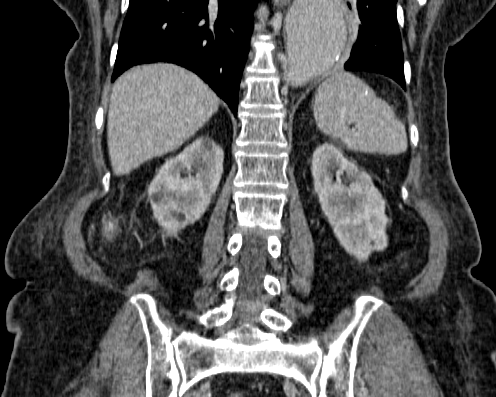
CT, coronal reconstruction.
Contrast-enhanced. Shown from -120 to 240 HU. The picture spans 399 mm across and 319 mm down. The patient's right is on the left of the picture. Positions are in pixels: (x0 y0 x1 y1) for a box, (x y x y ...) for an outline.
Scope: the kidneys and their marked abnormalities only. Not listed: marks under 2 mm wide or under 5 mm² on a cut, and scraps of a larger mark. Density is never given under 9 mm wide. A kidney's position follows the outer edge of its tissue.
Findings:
Right kidney tissue: outline (196 138 201 138 200 148 206 153 208 153 212 149 213 141 221 147 224 153 224 167 222 169 220 183 200 220 192 226 183 227 179 229 177 230 181 232 178 239 164 239 161 230 155 222 155 217 148 200 149 198 154 203 159 203 163 198 164 194 160 190 157 190 148 197 150 183 159 170 159 168 170 157 173 157 182 151). Left kidney (310 140 391 263).
- Focal lesion of the right kidney, at (145 184 151 189); seen only at its margin on this cut.
- Focal lesion of the right kidney, lateral interpolar region, 12 by 10 mm, at (149 189 165 204); average density 10 HU, darker than the nearby kidney tissue (about 95 HU).
- The right kidney has a focal lesion of 13 by 9 mm, at (170 210 187 225); attenuation near 5 HU, lower than the kidney tissue beside it (about 95 HU).
- 14 by 11 mm focal lesion of the right kidney, upper pole, at (199 135 214 154); about 30 HU inside, hypodense to the adjacent parenchyma (85 HU).
- Right renal focal lesion, at (203 187 209 193); only its edge is cut here.
- 5 by 5 mm focal lesion of the left kidney, lower pole, at (369 239 376 247).